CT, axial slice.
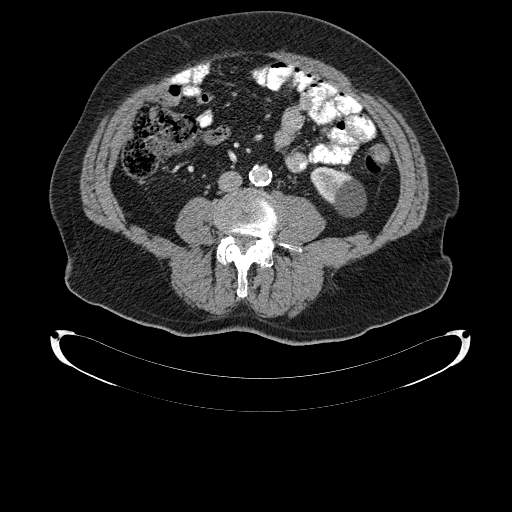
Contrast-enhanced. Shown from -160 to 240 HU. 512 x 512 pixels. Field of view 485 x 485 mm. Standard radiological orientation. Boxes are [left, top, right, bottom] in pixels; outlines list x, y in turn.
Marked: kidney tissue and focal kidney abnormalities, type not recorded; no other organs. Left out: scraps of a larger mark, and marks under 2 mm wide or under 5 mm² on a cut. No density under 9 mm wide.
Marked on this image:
The right kidney is not seen on this cut. Left kidney tissue: outline [318, 168, 333, 169, 345, 173, 351, 177, 351, 179, 343, 182, 339, 189, 335, 193, 334, 204, 328, 202, 320, 194, 312, 182, 312, 172], cut through its lower pole.
- The left kidney has a lesion of 3.7 x 3.2 cm, posterolateral part, at [333, 178, 367, 218]; mean about 5 HU, near water density, lower than the kidney tissue beside it (about 115 HU).